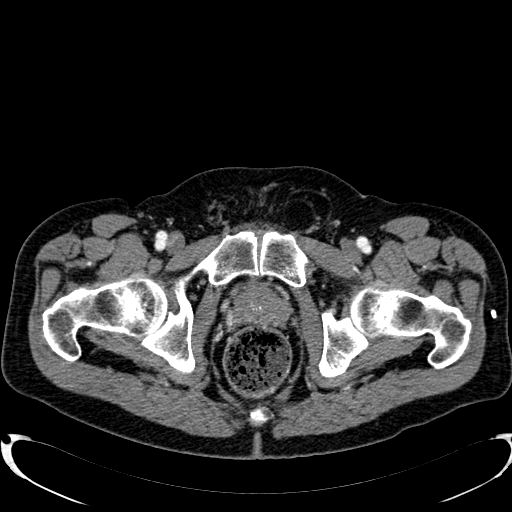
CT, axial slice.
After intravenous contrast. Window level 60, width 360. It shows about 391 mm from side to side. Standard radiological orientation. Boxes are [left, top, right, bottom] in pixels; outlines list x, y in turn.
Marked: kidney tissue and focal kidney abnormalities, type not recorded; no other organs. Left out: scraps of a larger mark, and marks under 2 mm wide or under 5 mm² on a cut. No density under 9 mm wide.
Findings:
The slice lies below the level of the kidney, by about 18 cm; no kidney tissue is cut.